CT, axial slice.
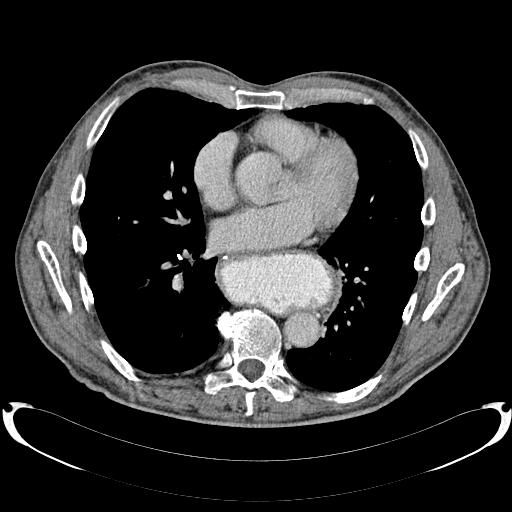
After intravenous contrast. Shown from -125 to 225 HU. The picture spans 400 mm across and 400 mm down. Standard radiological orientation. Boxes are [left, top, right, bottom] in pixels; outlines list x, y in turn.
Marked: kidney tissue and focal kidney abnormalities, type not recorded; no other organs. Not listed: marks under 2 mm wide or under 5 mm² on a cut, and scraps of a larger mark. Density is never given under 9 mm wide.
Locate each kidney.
No kidney is on this slice, which lies roughly 6 cm above the level of the kidneys.
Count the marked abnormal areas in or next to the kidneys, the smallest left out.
None.